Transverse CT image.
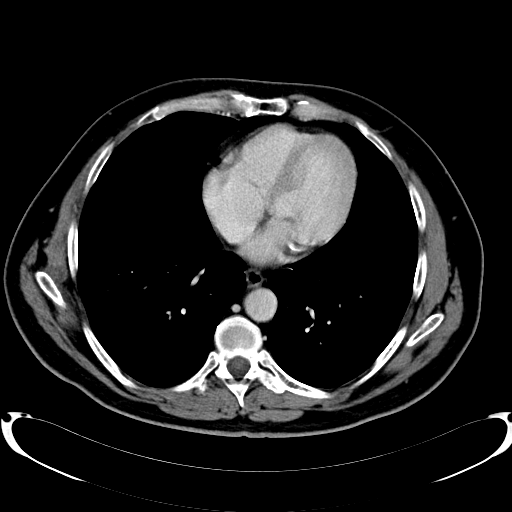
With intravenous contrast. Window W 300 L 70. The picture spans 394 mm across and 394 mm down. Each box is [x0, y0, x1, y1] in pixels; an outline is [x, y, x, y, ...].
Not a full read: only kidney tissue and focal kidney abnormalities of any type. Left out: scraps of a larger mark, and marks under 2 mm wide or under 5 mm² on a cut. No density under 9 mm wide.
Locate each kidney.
This slice is about 9 cm above the level of the kidneys and shows no kidney.
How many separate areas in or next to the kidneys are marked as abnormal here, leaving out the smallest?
None.